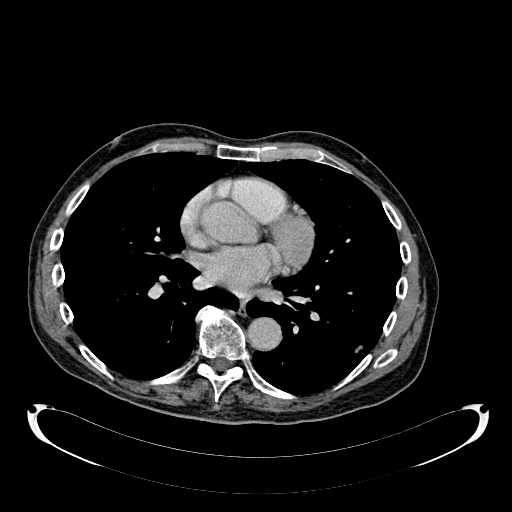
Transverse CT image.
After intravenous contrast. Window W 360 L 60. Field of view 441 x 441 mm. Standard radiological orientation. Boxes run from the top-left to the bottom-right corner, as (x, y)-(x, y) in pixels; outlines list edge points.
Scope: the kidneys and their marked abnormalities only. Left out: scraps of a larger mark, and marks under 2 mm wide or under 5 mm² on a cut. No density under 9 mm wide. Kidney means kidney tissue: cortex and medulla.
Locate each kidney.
This slice is about 10 cm above the level of the kidneys and shows no kidney.
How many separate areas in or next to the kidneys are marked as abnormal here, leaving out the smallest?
None.